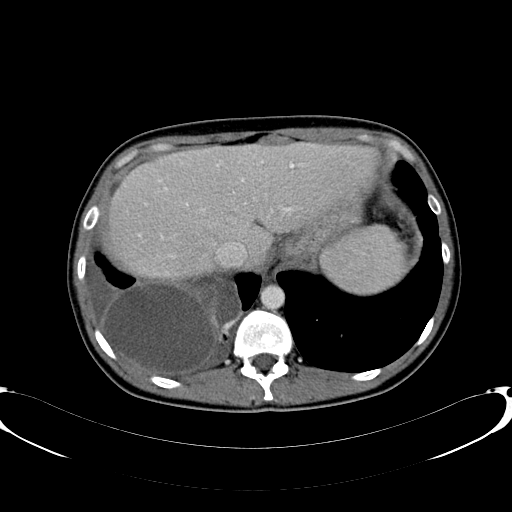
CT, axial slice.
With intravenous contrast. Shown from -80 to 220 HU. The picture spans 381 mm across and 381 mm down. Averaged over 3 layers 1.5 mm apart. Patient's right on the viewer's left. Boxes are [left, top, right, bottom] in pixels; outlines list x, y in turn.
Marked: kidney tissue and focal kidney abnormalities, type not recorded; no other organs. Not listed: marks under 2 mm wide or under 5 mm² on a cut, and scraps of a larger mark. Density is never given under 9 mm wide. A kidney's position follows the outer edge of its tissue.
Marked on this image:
This slice is less than 3 cm above the level of the kidneys and shows no kidney.